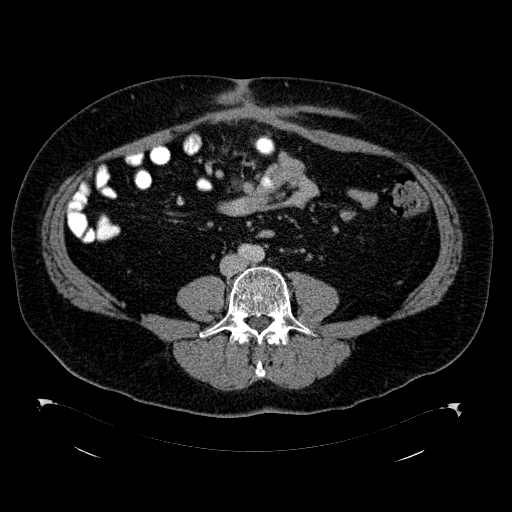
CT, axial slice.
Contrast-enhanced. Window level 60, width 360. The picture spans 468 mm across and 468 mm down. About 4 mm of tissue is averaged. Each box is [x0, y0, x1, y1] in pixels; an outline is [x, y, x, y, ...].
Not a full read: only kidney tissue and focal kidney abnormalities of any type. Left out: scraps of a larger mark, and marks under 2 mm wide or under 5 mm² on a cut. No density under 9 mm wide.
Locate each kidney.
This slice is roughly 3 cm below the level of the kidneys and shows no kidney.
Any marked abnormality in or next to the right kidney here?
No.
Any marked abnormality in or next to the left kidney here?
No.